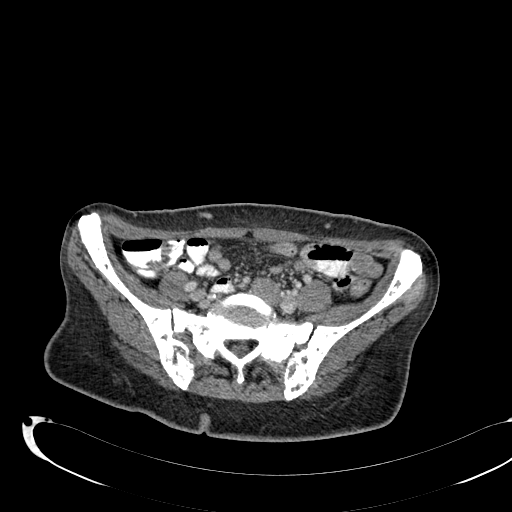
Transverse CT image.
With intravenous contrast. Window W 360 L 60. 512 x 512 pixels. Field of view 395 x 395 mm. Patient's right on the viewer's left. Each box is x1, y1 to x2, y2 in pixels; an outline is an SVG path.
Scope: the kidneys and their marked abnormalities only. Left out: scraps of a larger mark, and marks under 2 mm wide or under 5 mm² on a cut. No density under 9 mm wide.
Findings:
No kidney is on this slice, which lies roughly 4 cm below the level of the kidneys.